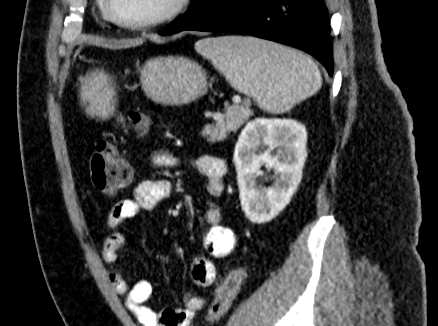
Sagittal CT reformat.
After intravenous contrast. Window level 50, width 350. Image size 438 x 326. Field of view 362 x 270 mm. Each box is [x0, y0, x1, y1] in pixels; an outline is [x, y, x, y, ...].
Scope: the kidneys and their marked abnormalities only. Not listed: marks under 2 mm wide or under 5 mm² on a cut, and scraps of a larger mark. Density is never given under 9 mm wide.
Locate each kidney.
The left renal parenchyma is at [232, 116, 309, 226].
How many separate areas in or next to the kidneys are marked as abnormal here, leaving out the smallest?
None.
The left kidney shows no marked focal lesion here.